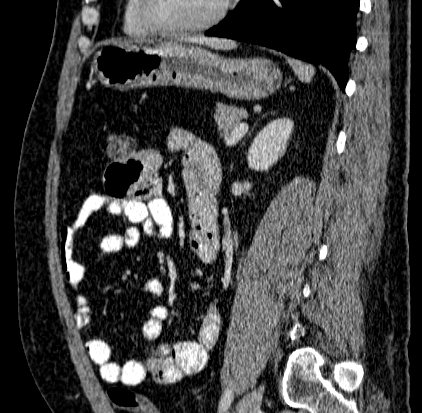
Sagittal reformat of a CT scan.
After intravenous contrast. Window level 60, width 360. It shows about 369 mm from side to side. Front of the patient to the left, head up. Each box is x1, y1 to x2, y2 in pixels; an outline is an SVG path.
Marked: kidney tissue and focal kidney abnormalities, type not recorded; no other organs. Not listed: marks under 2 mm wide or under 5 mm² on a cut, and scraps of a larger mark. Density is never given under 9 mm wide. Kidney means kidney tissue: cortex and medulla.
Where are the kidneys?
Left kidney tissue: x1=246 y1=116 x2=295 y2=172.
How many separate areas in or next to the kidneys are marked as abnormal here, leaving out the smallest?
None.
The left kidney shows no marked focal lesion here.